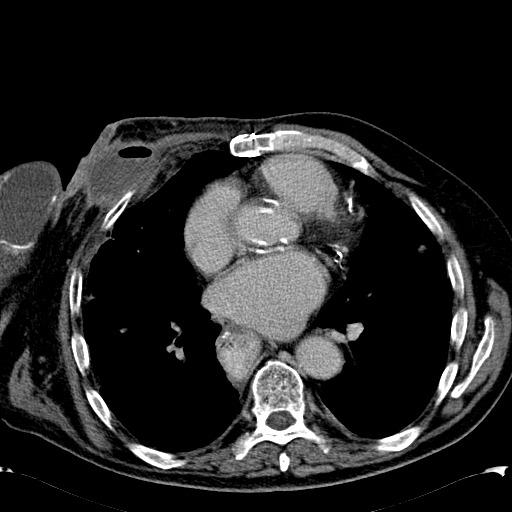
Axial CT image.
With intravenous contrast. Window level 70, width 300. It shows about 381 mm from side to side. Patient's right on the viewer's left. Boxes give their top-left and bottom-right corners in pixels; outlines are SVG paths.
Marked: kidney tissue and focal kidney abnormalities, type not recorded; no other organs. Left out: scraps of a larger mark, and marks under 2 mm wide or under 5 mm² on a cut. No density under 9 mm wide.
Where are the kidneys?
No kidney is on this slice, which lies about 12 cm above the level of the kidneys.
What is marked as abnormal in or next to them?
None.